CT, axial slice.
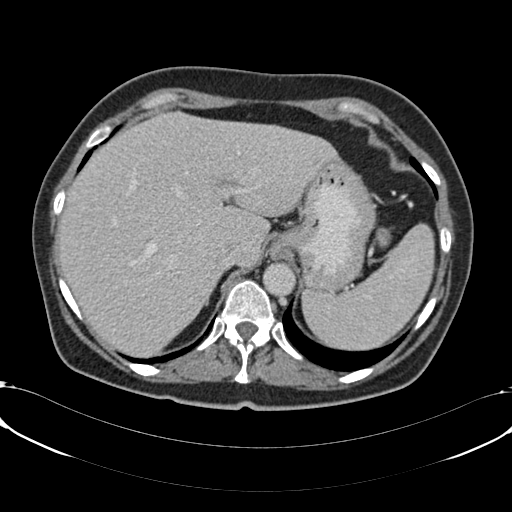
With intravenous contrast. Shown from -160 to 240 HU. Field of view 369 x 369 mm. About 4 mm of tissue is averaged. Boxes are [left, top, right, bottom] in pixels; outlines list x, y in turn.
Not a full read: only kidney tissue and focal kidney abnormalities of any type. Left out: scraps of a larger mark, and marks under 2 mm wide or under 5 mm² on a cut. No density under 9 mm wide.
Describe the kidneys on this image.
This slice is less than 3 cm above the level of the kidneys and shows no kidney.